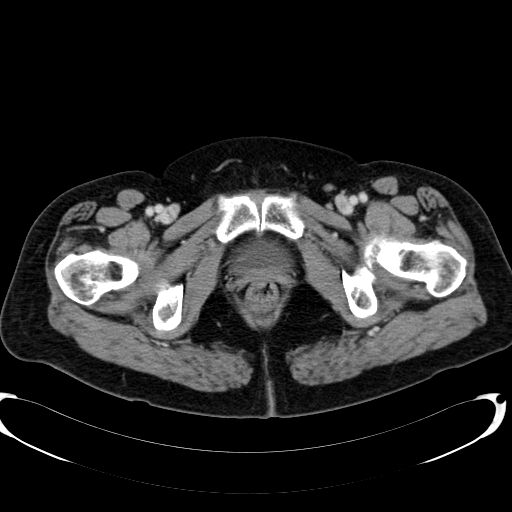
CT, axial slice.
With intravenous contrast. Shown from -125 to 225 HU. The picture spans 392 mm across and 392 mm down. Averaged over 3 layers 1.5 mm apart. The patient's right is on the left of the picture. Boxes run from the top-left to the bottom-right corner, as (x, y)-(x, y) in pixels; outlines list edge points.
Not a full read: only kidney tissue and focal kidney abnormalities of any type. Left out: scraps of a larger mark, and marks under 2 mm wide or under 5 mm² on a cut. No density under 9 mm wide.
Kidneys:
This slice is roughly 19 cm below the level of the kidneys and shows no kidney.